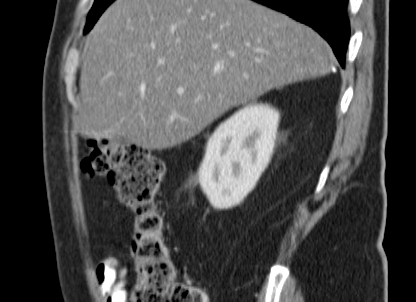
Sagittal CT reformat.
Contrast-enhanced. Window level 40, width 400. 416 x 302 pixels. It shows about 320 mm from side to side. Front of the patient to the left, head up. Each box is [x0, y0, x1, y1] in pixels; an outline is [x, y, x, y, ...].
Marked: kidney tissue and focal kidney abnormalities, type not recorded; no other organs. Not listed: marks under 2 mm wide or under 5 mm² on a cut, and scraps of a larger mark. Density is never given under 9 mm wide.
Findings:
Right kidney tissue: [197, 101, 282, 211].
No abnormality is recorded in the right kidney on this cut.